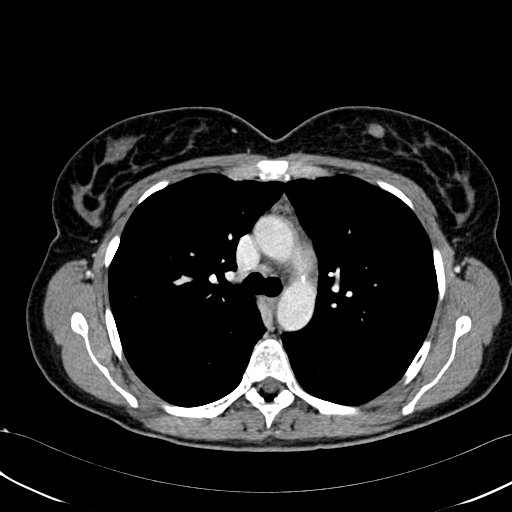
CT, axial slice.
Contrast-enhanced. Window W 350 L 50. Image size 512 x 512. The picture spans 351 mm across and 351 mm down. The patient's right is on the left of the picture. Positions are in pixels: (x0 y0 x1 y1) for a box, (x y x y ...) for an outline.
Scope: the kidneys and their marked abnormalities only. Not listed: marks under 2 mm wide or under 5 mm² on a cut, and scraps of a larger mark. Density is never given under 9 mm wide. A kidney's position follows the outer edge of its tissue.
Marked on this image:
No kidney is on this slice, which lies roughly 15 cm above the level of the kidneys.